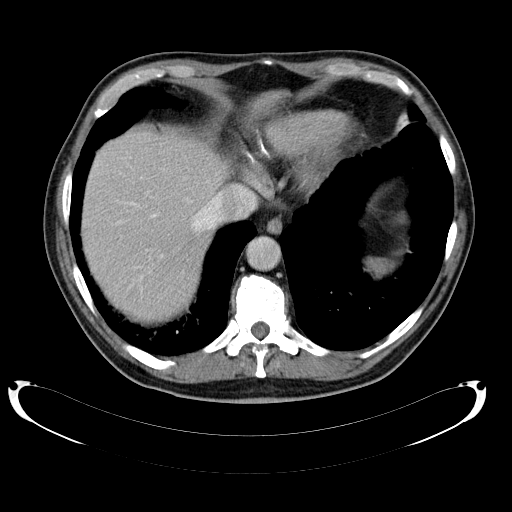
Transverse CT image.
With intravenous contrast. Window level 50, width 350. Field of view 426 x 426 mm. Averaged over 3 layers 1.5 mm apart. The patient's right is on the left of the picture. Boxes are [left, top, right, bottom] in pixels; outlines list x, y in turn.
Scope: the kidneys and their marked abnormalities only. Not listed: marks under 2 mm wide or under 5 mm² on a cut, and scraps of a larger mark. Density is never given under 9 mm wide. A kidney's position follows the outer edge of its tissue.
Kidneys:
The slice lies above the level of the kidneys, by roughly 4 cm; no kidney tissue is cut.